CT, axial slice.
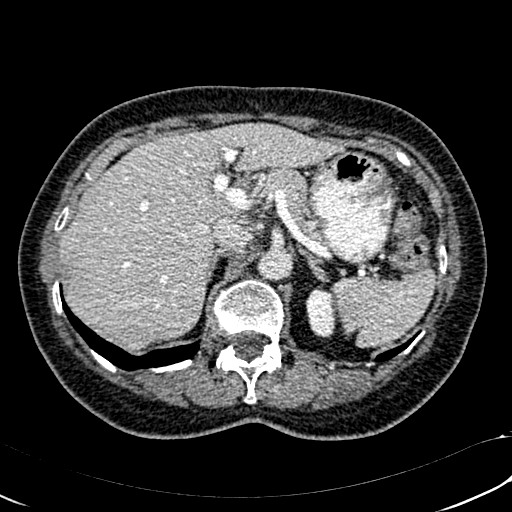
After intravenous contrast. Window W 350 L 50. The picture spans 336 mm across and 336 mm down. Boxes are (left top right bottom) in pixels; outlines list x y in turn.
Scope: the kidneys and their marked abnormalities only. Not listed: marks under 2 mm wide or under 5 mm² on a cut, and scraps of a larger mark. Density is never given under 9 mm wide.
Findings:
No right kidney on this image. Left kidney tissue: outline (315 290 326 291 330 295 333 303 335 314 335 329 333 333 329 336 317 335 313 331 310 325 307 302 311 293), cut through its upper pole.
No focal abnormality is marked in the left kidney on this image.